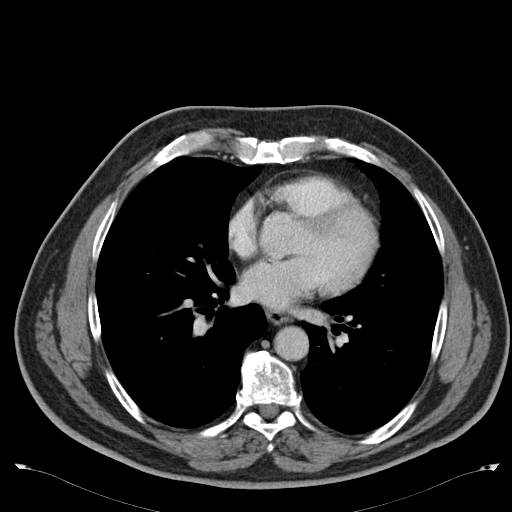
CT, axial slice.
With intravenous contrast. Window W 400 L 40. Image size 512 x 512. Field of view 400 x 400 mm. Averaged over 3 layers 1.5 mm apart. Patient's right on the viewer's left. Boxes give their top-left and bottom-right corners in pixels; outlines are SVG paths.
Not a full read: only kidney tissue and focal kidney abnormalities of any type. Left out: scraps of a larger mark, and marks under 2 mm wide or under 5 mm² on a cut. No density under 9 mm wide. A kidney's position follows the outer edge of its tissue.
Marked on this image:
This slice is roughly 11 cm above the level of the kidneys and shows no kidney.